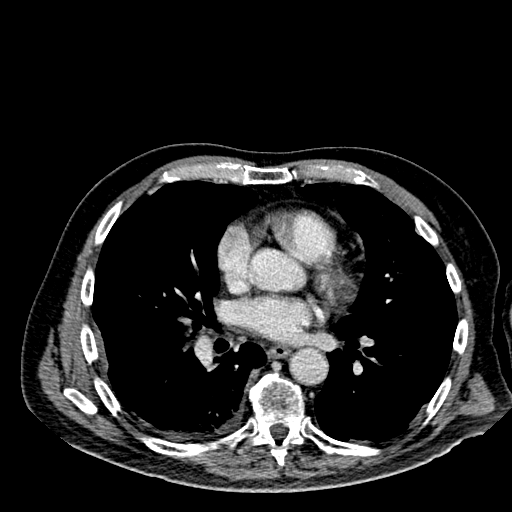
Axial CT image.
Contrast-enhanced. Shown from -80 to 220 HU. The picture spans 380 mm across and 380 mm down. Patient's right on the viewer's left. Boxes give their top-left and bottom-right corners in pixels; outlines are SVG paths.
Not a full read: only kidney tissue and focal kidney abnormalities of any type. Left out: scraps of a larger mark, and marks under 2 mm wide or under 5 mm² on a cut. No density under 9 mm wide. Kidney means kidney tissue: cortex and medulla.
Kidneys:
No kidney is on this slice, which lies roughly 12 cm above the level of the kidney.